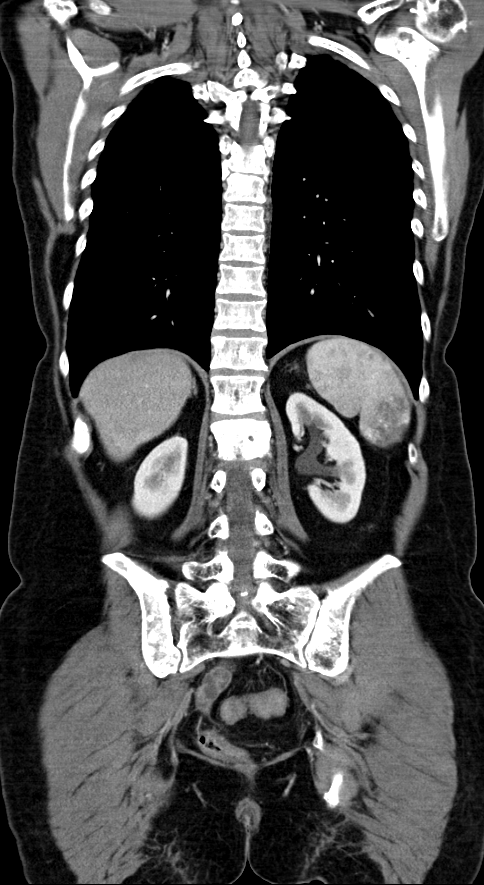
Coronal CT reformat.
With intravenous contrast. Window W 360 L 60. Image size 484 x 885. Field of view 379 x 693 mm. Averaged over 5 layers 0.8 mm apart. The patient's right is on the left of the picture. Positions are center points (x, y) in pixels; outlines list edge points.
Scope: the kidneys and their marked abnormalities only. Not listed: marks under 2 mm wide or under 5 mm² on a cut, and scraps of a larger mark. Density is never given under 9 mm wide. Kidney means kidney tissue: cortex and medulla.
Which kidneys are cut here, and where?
Right kidney tissue: outline (173, 436) (180, 436) (186, 439) (187, 441) (186, 465) (184, 479) (181, 488) (176, 498) (169, 505) (164, 513) (161, 515) (143, 515) (138, 511) (134, 503) (135, 476) (139, 468) (150, 453) (156, 447). Left kidney tissue: outline (297, 393) (308, 396) (327, 409) (340, 420) (358, 442) (364, 462) (366, 478) (358, 510) (356, 514) (347, 521) (332, 521) (316, 505) (311, 497) (311, 485) (315, 485) (325, 491) (338, 490) (340, 489) (338, 487) (338, 483) (340, 480) (341, 473) (338, 463) (328, 458) (327, 449) (329, 444) (329, 439) (318, 426) (307, 425) (304, 429) (304, 432) (298, 437) (293, 432) (292, 425) (286, 413) (286, 403) (290, 397).
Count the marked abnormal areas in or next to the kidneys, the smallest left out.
None.
No focal abnormality is marked in either kidney on this image.